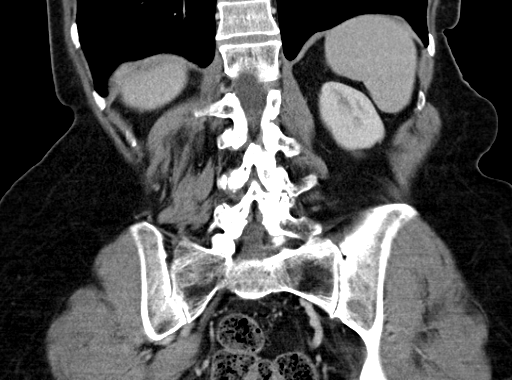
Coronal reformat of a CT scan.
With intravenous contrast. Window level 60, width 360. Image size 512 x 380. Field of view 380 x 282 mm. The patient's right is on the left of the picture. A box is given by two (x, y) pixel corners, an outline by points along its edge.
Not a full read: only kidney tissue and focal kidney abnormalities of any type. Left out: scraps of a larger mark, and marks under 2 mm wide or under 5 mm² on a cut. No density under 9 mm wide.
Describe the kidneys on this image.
The right kidney is not seen on this cut. The left renal parenchyma is at (317, 79)-(386, 153).
The left kidney shows no marked lesion here.